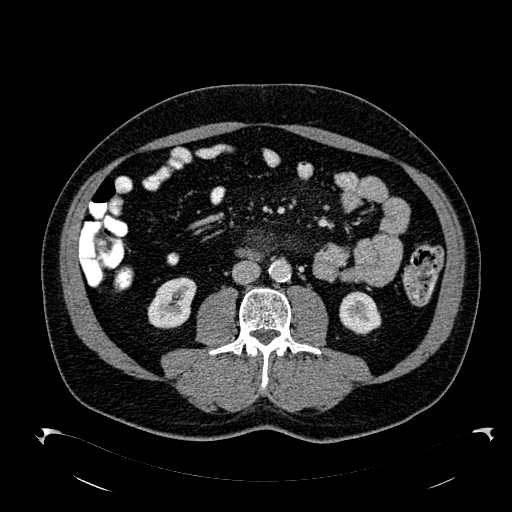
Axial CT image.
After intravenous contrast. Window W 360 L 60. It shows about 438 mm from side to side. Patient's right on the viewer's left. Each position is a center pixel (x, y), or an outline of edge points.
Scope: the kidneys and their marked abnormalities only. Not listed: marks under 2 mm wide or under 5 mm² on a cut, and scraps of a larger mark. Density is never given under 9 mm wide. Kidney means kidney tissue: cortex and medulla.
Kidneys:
Right kidney tissue: outline (176, 278) (188, 278) (195, 284) (195, 294) (189, 305) (190, 317) (187, 321) (185, 321) (179, 326) (156, 326) (150, 320) (150, 303) (155, 298) (156, 291) (160, 286) (166, 284) (169, 280), at the level of its lower pole. Left kidney tissue: outline (352, 293) (364, 293) (370, 298) (374, 303) (378, 314) (381, 318) (381, 323) (379, 326) (371, 328) (368, 332) (361, 332) (343, 324) (340, 311) (345, 298), cut through its lower pole.
No focal abnormality is recorded in either kidney on this cut.